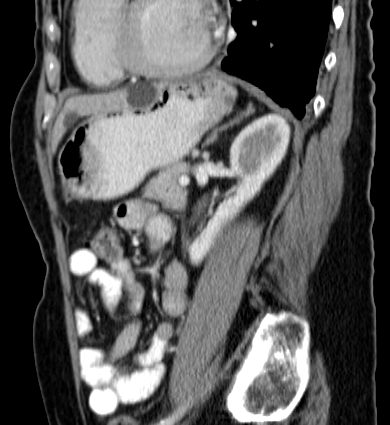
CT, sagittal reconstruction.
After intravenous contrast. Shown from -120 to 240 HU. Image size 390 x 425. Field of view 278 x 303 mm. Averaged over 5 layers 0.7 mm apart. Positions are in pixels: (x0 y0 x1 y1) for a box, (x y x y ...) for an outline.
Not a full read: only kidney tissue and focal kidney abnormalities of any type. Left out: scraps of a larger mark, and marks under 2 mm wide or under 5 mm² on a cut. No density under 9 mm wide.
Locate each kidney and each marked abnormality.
Left kidney tissue: (186 111 292 267).
No focal abnormality is marked in the left kidney on this image.